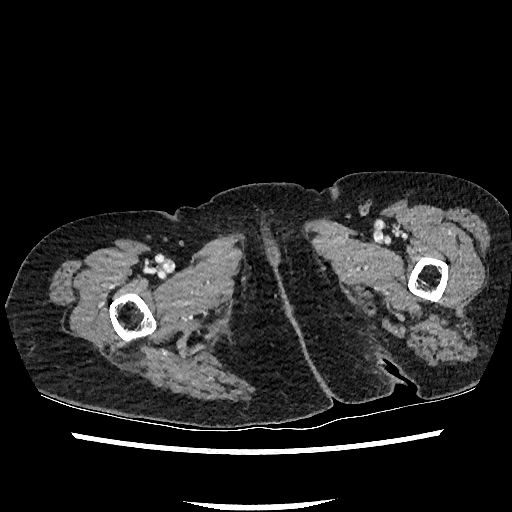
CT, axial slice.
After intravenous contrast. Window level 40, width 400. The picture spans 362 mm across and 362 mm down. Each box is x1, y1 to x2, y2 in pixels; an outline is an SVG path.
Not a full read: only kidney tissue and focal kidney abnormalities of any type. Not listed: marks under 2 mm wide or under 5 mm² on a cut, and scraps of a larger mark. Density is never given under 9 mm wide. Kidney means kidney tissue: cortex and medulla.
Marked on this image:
No kidney is on this slice, which lies about 22 cm below the level of the kidneys.